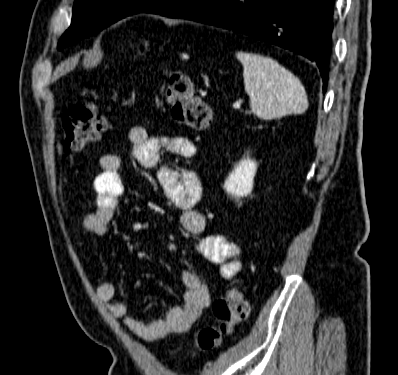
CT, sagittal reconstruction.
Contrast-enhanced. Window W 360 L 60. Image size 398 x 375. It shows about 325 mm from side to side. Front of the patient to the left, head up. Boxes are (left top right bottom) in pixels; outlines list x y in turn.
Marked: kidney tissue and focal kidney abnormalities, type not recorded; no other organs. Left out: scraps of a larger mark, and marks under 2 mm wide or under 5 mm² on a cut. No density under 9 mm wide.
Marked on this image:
The left renal parenchyma is at (224 158 258 198).
No focal abnormality is marked in the left kidney on this image.